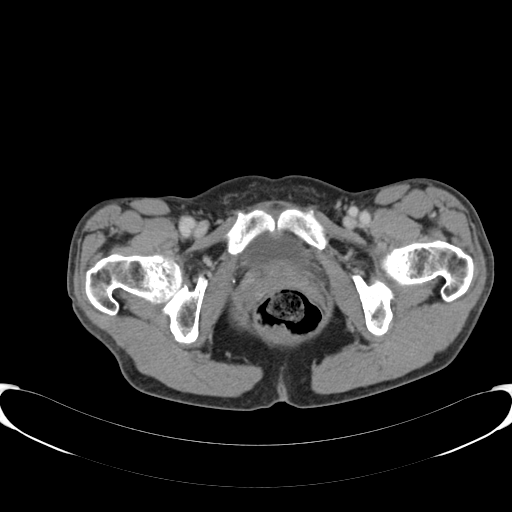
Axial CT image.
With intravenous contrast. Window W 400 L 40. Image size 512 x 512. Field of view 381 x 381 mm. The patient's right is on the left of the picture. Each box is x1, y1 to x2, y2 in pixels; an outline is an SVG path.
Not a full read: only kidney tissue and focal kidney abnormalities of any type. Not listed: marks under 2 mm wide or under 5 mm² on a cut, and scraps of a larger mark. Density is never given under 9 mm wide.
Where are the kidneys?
The slice lies below the level of the kidneys, by roughly 15 cm; no kidney tissue is cut.
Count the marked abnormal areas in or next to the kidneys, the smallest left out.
None.